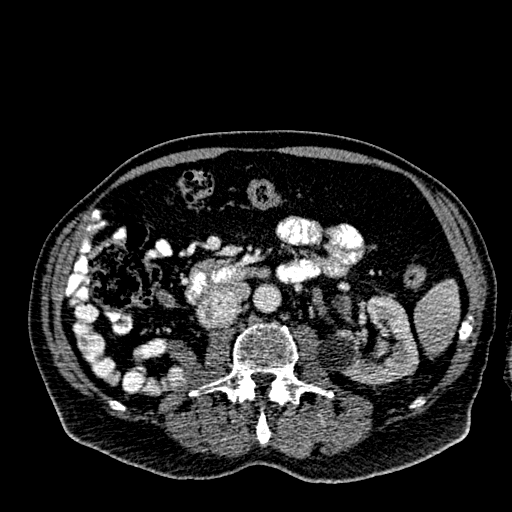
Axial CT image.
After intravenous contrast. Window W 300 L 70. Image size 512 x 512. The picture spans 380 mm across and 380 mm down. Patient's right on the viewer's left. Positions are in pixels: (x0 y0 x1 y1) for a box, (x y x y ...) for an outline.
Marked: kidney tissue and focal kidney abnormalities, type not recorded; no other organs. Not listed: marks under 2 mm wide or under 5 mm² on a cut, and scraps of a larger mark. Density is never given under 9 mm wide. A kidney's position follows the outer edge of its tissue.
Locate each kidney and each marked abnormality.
Right kidney tissue: outline (216 292 229 292 233 294 238 300 240 306 239 318 230 328 225 330 209 330 202 325 198 316 198 305 201 301 204 298); the outlined structure lies near the midline and may not be kidney. Left kidney tissue: outline (374 297 390 299 398 303 405 311 412 329 414 341 417 348 417 356 417 357 419 355 419 361 414 372 409 377 390 385 363 384 347 376 336 372 340 372 347 369 352 364 354 359 354 352 349 342 345 338 335 335 341 331 350 331 349 332 353 334 365 350 375 358 387 358 393 354 393 330 393 329 392 331 387 326 380 322 374 322 368 314 369 300); the slice crosses its middle third.
Abnormality of the left kidney, medial part, 29 mm, at (315 335 355 373); mean about -25 HU, darker than the nearby kidney tissue (about 65 HU).
The right kidney shows no marked abnormality here.